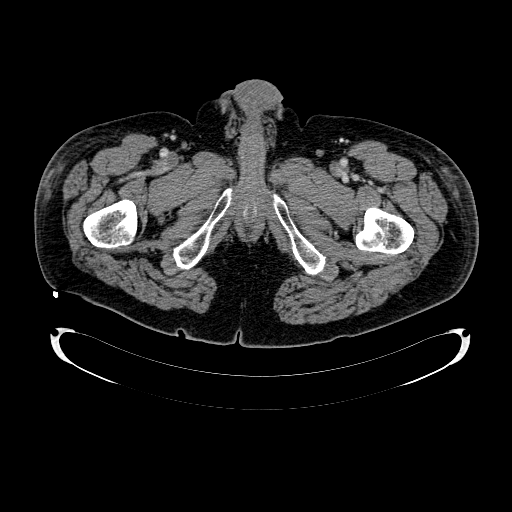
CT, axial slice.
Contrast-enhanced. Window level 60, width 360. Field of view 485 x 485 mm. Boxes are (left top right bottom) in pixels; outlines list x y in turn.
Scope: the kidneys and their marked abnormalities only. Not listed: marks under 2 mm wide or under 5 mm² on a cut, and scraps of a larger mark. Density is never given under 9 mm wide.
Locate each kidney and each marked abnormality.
This slice is roughly 21 cm below the level of the kidneys and shows no kidney.